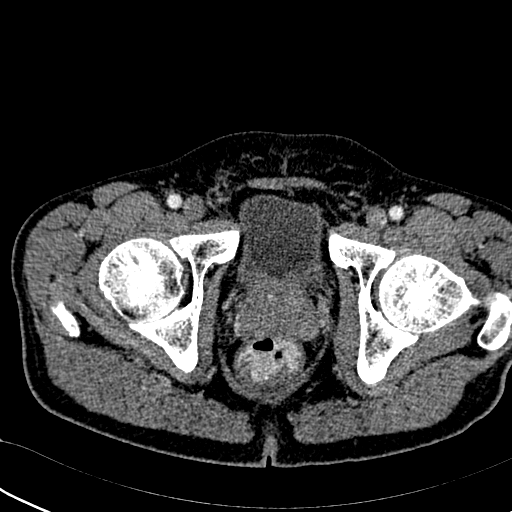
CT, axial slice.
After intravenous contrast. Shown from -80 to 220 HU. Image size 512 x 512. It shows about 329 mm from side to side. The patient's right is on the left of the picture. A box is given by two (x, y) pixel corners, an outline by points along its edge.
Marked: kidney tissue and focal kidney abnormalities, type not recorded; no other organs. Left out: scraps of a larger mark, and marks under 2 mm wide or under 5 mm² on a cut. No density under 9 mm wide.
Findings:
No kidney is on this slice, which lies roughly 19 cm below the level of the kidney.